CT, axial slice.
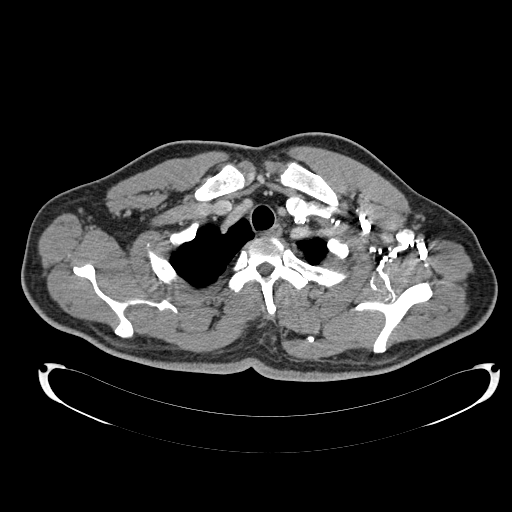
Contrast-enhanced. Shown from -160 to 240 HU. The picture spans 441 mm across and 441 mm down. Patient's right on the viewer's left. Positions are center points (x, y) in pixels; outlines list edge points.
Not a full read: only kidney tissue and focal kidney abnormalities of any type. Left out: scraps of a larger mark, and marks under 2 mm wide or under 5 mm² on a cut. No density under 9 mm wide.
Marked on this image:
The slice lies above the level of the kidneys, by roughly 23 cm; no kidney tissue is cut.